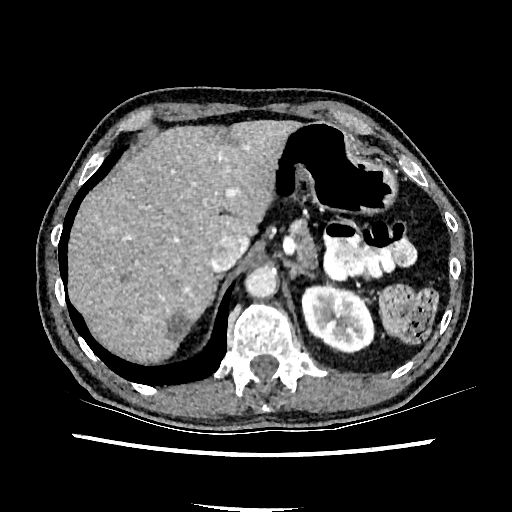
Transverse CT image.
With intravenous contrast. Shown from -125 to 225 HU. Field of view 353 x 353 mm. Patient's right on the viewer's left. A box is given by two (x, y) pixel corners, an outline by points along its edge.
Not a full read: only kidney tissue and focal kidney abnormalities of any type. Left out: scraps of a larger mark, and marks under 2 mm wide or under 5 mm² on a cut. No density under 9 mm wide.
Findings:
No right kidney on this image. The left renal parenchyma is at (300, 284)-(376, 355), at the level of its upper pole.